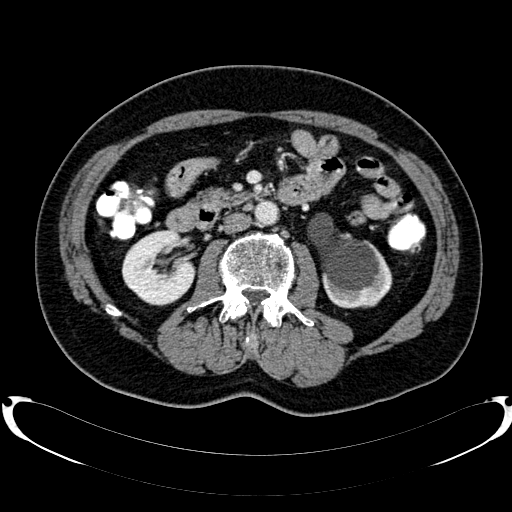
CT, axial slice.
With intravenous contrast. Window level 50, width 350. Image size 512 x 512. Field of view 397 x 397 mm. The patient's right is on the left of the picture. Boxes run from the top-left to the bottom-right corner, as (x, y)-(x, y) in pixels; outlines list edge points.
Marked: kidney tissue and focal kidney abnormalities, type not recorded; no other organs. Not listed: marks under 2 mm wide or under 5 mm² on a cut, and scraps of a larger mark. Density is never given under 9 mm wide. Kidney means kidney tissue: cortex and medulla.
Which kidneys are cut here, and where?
Right kidney (120, 229)-(196, 307), cut through its mid portion. The left renal parenchyma is at (320, 240)-(394, 310).
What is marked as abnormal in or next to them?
No focal abnormality is marked in either kidney on this image.